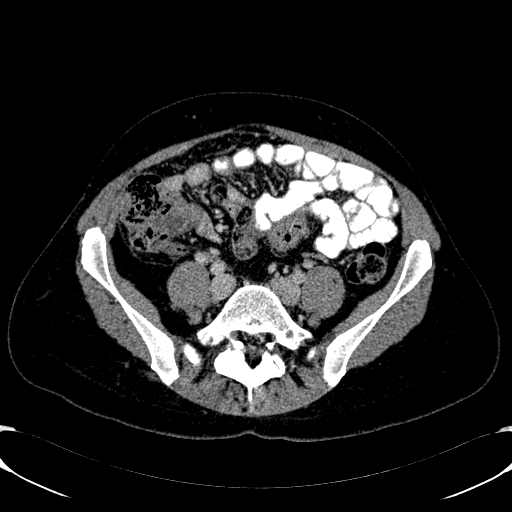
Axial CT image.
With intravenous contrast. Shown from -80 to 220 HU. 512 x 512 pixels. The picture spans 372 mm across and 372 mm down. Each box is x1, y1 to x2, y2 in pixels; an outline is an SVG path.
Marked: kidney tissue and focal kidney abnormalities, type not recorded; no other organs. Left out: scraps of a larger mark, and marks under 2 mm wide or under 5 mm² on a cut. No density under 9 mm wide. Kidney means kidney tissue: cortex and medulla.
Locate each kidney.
No kidney is on this slice, which lies roughly 4 cm below the level of the kidneys.
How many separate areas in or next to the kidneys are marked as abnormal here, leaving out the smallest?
None.